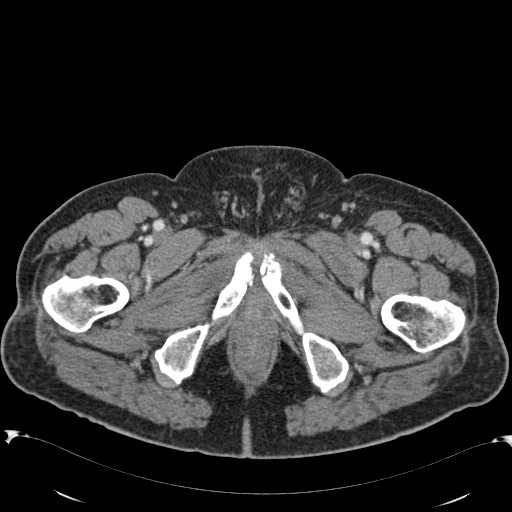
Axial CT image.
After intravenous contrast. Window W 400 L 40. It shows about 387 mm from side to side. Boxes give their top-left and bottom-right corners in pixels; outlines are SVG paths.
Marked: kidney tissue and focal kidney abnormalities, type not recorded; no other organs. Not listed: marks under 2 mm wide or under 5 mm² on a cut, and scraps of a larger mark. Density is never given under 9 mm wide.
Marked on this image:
This slice is roughly 22 cm below the level of the kidneys and shows no kidney.